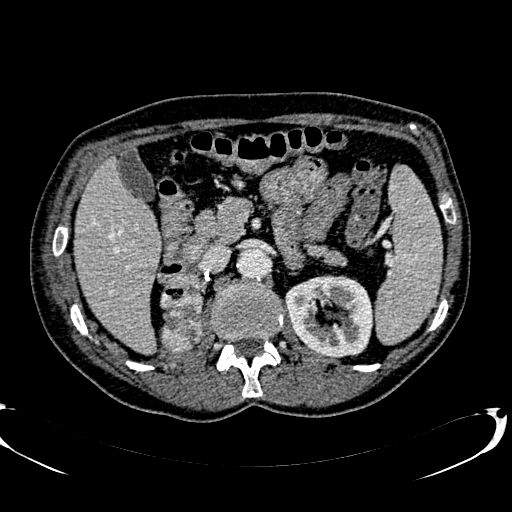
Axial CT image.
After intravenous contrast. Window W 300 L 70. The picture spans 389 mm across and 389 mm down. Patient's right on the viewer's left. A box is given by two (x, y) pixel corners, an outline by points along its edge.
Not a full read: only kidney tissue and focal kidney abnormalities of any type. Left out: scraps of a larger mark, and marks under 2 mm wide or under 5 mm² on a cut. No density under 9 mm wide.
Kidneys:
The right kidney is absent. Left kidney (284, 274)-(374, 360).